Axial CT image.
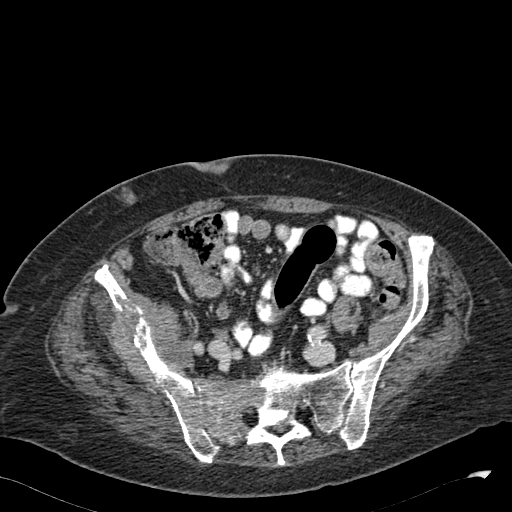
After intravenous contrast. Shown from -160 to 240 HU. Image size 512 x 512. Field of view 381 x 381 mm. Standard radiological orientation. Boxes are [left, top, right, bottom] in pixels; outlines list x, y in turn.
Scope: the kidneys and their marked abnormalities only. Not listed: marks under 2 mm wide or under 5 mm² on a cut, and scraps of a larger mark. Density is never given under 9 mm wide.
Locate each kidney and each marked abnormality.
No kidney is on this slice, which lies roughly 6 cm below the level of the kidneys.